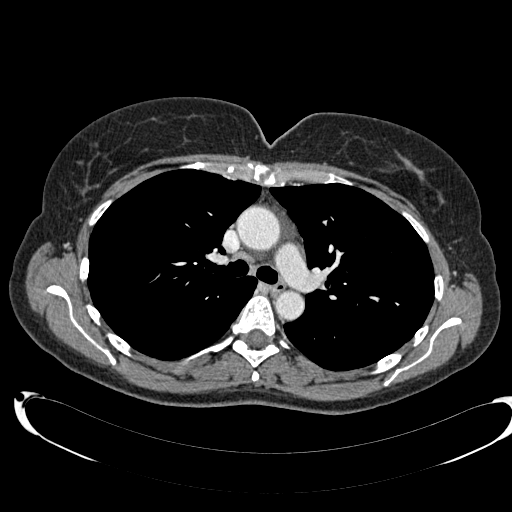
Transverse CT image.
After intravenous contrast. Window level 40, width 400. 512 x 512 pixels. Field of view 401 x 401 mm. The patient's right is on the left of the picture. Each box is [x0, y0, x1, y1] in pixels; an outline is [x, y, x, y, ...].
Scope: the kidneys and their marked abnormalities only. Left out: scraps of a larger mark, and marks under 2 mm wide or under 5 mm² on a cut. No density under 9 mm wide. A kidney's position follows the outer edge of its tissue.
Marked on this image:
This slice is about 18 cm above the level of the kidneys and shows no kidney.